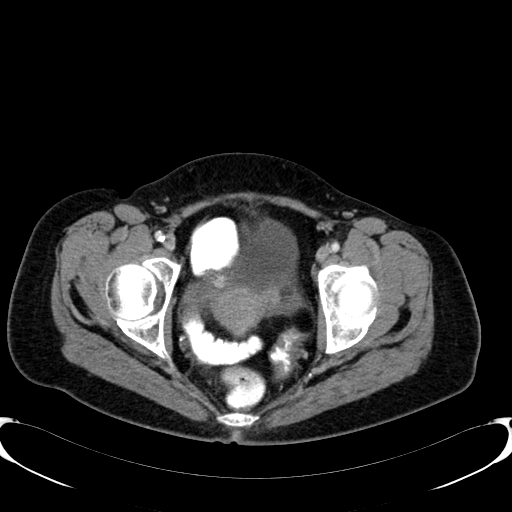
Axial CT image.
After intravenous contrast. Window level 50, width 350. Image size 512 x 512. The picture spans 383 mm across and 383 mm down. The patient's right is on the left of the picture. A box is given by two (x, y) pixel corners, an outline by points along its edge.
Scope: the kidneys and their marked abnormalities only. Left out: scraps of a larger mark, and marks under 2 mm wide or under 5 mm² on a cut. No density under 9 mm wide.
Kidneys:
No kidney is on this slice, which lies about 15 cm below the level of the kidneys.